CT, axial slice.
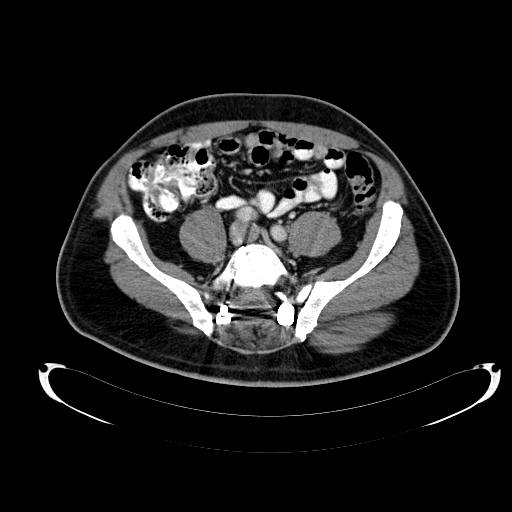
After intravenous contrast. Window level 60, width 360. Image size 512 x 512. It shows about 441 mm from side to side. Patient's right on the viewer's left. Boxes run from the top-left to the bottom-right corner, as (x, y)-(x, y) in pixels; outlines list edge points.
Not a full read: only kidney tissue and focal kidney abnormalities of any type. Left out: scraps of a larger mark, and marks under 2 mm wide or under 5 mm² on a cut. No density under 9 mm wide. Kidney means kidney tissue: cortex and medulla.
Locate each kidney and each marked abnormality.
No kidney is on this slice, which lies roughly 6 cm below the level of the kidneys.